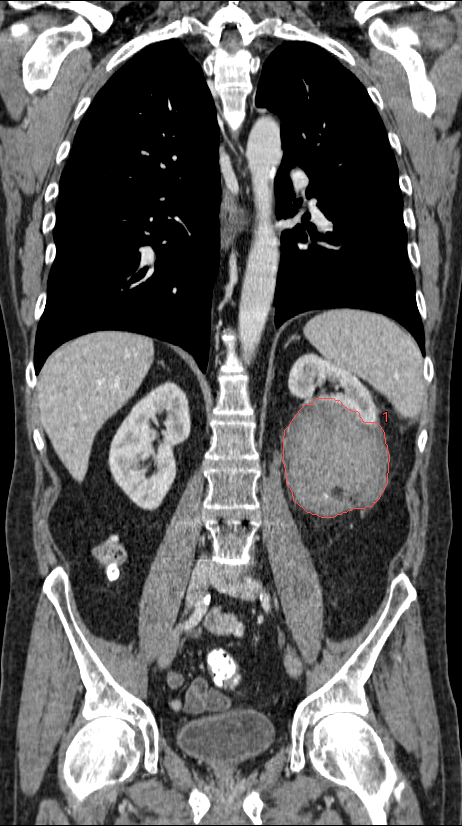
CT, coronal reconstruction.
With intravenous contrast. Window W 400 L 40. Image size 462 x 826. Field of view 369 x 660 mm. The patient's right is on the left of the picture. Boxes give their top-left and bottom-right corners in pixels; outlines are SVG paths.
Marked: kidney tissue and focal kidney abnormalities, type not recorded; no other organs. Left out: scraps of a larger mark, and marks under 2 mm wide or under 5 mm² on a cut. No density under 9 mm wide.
The right renal parenchyma is at x1=108 y1=380 x2=193 y2=513. Left kidney tissue: outline M302 355H318L322 359H325L334 366H337L343 370H348L370 392L372 399L379 411V426L374 424L362 423L357 416V413H352L348 411L339 402H335L333 400H316L318 396L322 394H338L341 388V386L338 383H333L331 381H320L317 383L314 390L315 400L312 402L303 400L292 394L289 387V376L291 368L297 359Z.
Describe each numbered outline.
1. Focal abnormality of the left kidney, 9.5 x 8.9 cm, attenuation near 55 HU, lower than the kidney tissue beside it (about 120 HU).